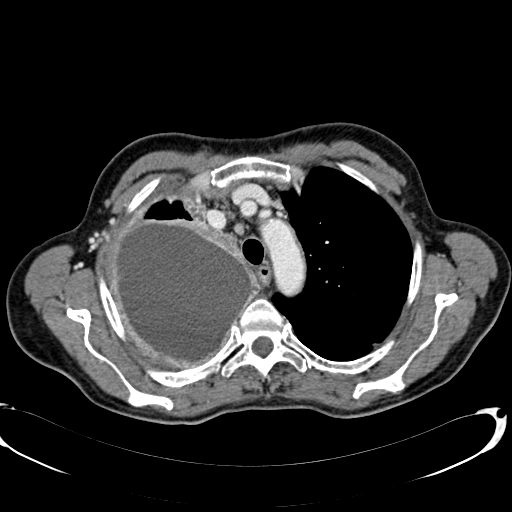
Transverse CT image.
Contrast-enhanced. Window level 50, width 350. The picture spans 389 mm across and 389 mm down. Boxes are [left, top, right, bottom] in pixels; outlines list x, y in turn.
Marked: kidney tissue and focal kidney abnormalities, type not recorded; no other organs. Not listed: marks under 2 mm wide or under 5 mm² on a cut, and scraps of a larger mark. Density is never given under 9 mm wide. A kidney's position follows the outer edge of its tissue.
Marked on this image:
The slice lies above the level of the kidney, by roughly 22 cm; no kidney tissue is cut.